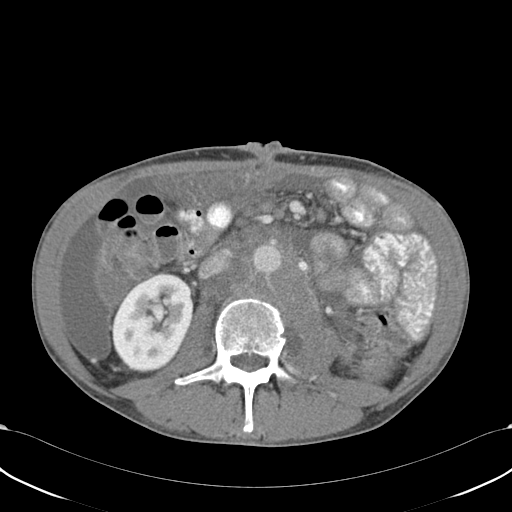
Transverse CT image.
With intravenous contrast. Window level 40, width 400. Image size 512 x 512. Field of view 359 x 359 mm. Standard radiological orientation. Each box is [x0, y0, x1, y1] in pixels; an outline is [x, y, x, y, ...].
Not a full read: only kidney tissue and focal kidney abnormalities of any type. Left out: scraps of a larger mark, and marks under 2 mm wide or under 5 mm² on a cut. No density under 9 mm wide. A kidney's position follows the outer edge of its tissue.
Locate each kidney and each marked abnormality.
Right kidney tissue: [111, 273, 195, 374]. There is no left kidney.
No abnormality is recorded in the right kidney on this cut.